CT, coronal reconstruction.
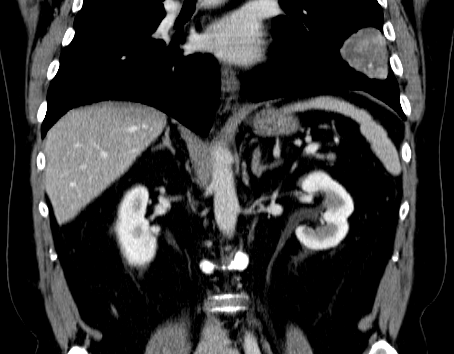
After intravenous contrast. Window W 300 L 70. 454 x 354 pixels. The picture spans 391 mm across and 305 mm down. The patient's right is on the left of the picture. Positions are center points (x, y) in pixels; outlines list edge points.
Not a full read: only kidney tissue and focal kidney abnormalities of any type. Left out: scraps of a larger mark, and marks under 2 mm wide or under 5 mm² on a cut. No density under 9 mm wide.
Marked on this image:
Right kidney tissue: outline (138, 185) (143, 185) (147, 189) (148, 201) (145, 212) (145, 218) (148, 220) (150, 229) (156, 236) (156, 248) (154, 257) (152, 261) (143, 268) (134, 267) (126, 260) (122, 249) (119, 245) (116, 234) (116, 223) (118, 219) (118, 209) (120, 203) (124, 198) (126, 192). Left kidney tissue: outline (314, 171) (325, 172) (335, 181) (342, 185) (352, 198) (354, 205) (353, 212) (347, 221) (348, 231) (346, 236) (335, 247) (319, 251) (314, 251) (305, 247) (299, 241) (296, 235) (296, 228) (298, 226) (305, 226) (307, 228) (315, 229) (318, 226) (324, 225) (326, 223) (324, 219) (324, 214) (326, 211) (326, 208) (324, 205) (325, 197) (321, 194) (310, 195) (303, 191) (300, 186) (302, 179).
No focal abnormality is marked in either kidney on this image.